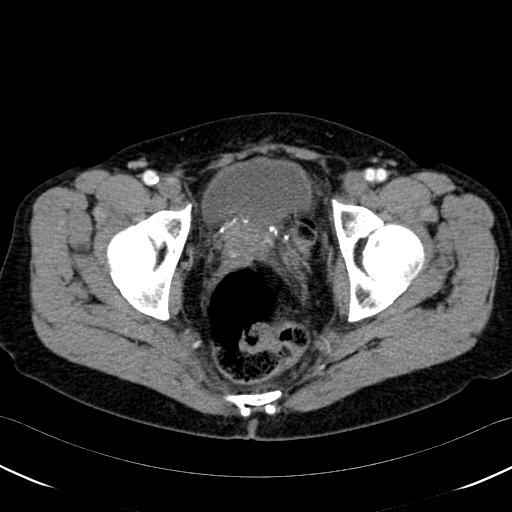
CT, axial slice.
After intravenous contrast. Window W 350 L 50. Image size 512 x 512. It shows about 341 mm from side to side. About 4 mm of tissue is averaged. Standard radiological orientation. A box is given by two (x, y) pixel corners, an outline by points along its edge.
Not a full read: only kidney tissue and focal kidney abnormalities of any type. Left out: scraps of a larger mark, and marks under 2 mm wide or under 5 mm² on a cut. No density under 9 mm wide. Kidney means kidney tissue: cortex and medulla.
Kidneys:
The slice lies below the level of the kidneys, by roughly 17 cm; no kidney tissue is cut.